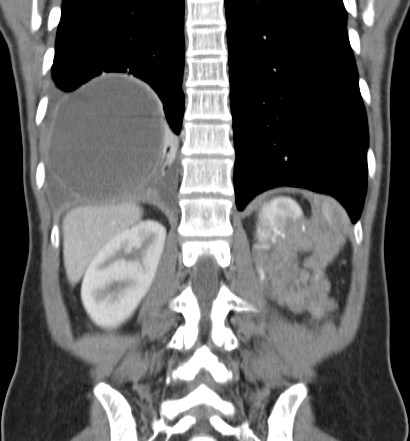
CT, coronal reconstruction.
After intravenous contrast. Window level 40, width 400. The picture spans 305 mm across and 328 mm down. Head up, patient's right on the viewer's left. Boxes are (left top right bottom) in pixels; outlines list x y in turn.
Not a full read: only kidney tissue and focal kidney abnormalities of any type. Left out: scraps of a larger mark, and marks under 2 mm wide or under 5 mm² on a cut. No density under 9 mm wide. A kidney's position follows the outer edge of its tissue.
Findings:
Right kidney tissue: (80 218 167 330). Left kidney tissue: outline (278 197 287 197 295 200 304 215 289 216 287 220 283 222 280 226 272 226 266 230 270 234 271 239 266 241 255 242 255 236 260 228 258 225 258 218 261 214 260 208 264 204).
86 x 70 mm focal abnormality of the left kidney, outline (311 202 331 204 324 209 327 210 325 213 326 215 330 215 330 210 338 210 345 214 343 216 349 220 349 232 344 235 344 239 346 242 341 247 337 255 333 258 333 261 325 269 324 276 322 278 323 282 330 283 330 289 327 293 327 295 335 303 334 307 329 310 329 312 324 314 320 318 311 318 310 314 307 312 291 312 292 310 287 308 286 305 280 304 277 300 271 299 268 296 266 296 264 291 259 286 259 277 255 269 255 263 253 259 253 248 265 248 267 247 263 244 255 244 271 238 266 228 280 225 287 219 288 216 303 216 308 219 311 214); about 65 HU inside, darker than the nearby kidney tissue (about 125 HU).
No focal abnormality is marked in the right kidney on this image.